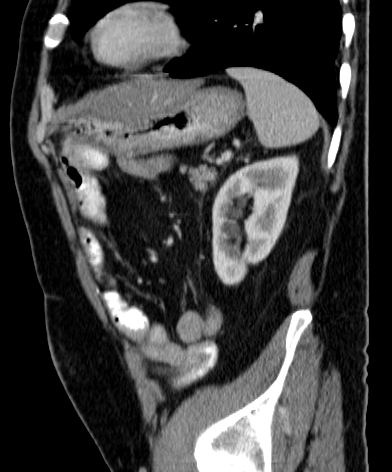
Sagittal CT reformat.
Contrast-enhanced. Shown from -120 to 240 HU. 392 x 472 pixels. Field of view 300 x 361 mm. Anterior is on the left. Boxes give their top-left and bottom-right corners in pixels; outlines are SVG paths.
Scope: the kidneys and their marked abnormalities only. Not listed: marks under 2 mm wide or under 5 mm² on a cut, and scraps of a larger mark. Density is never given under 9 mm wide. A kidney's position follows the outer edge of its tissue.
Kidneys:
Left kidney tissue: outline M292 155L297 157L299 168L292 192L291 203L287 212L286 222L278 240L266 258L261 262L251 265L248 268L245 277L240 283L233 286L225 285L219 278L215 270L212 247V207L220 188L234 172H236L246 164L266 160L272 157Z.
No focal abnormality is marked in the left kidney on this image.